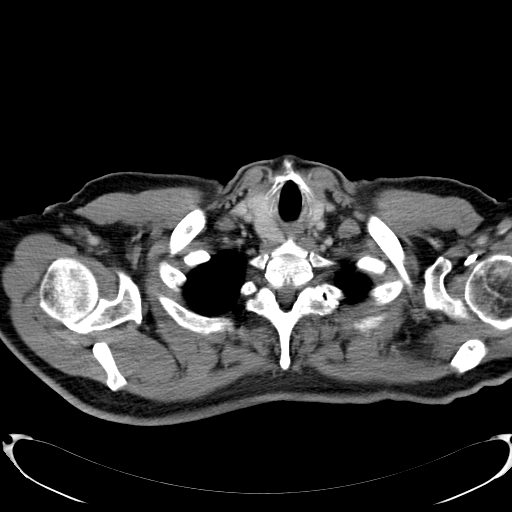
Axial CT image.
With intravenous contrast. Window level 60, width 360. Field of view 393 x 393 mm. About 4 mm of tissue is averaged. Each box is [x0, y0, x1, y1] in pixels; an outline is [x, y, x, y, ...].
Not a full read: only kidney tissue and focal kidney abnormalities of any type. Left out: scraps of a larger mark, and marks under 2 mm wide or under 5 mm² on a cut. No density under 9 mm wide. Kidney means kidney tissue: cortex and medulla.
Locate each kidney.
This slice is roughly 29 cm above the level of the kidneys and shows no kidney.
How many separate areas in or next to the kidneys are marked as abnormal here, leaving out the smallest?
None.